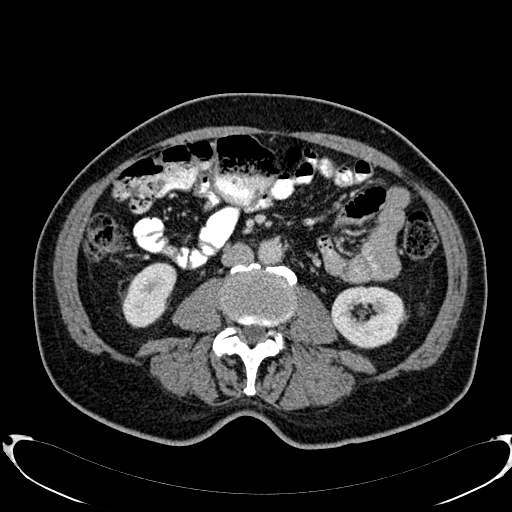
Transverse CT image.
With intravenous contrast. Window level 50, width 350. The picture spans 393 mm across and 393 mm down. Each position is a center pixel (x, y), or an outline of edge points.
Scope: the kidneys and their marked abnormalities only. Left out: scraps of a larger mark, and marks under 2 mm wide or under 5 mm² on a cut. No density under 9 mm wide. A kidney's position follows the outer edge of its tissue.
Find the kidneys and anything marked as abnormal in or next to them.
Right kidney tissue: outline (156, 263) (168, 264) (176, 271) (177, 275) (175, 284) (173, 285) (172, 291) (169, 294) (167, 301) (165, 302) (165, 309) (163, 314) (155, 322) (148, 324) (147, 326) (134, 326) (133, 324) (128, 322) (128, 320) (125, 317) (125, 298) (128, 295) (130, 284) (133, 282) (134, 277) (140, 274) (145, 268); the slice crosses its lower pole. Left kidney tissue: outline (356, 287) (377, 287) (387, 289) (397, 294) (403, 301) (405, 307) (405, 318) (397, 328) (396, 336) (388, 343) (374, 348) (358, 347) (341, 334) (339, 329) (336, 327) (334, 320) (332, 319) (332, 307) (334, 306) (334, 302) (337, 296) (348, 289), at the level of its lower pole.
No focal abnormality is marked in either kidney on this image.